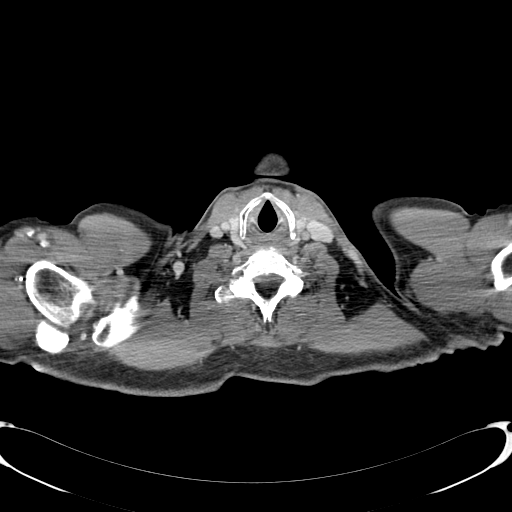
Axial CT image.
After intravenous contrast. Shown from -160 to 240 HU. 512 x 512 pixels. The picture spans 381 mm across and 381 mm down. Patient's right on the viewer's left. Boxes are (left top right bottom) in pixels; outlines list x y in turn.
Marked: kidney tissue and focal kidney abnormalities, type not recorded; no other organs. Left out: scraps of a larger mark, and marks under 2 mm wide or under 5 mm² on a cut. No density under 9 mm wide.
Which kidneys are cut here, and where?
The slice lies above the level of the kidneys, by roughly 30 cm; no kidney tissue is cut.
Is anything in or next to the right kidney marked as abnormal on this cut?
No.
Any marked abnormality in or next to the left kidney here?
No.